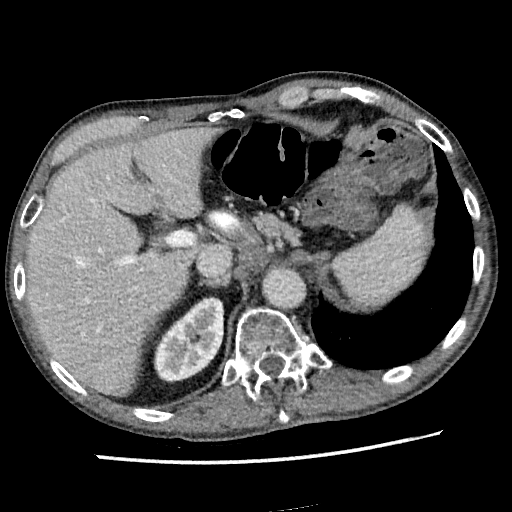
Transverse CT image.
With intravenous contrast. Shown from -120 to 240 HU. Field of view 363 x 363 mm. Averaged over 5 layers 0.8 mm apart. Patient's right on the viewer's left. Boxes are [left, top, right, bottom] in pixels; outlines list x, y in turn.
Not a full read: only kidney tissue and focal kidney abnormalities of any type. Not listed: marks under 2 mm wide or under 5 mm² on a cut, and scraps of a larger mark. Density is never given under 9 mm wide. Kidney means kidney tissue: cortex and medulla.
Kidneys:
The right renal parenchyma is at [153, 296, 226, 383], cut through its upper third. No left kidney on this image.
No focal abnormality is marked in the right kidney on this image.